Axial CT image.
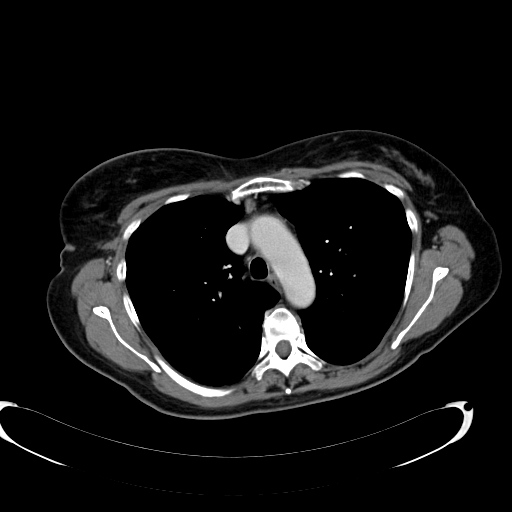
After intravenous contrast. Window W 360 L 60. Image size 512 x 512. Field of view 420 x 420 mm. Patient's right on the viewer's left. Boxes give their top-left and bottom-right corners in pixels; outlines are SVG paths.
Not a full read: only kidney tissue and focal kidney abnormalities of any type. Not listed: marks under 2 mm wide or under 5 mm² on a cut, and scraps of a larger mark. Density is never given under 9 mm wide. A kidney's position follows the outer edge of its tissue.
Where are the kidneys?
This slice is about 18 cm above the level of the kidneys and shows no kidney.
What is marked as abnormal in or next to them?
None.